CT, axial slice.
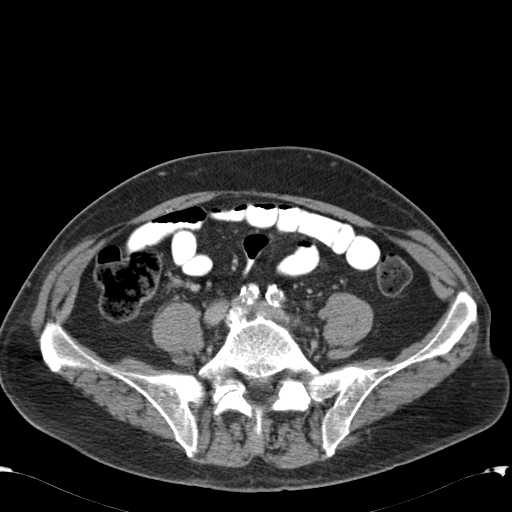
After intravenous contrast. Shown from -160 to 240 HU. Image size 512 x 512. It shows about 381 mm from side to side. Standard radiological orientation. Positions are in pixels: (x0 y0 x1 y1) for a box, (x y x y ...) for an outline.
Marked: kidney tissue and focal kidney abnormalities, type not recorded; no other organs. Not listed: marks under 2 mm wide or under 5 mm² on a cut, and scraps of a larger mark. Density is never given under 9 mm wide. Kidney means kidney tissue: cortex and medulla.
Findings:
This slice is roughly 6 cm below the level of the kidneys and shows no kidney.